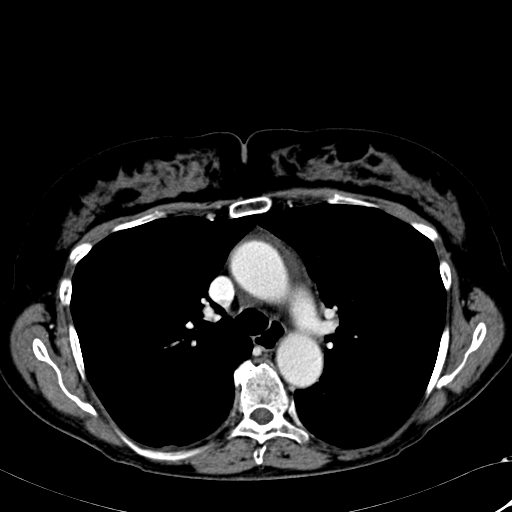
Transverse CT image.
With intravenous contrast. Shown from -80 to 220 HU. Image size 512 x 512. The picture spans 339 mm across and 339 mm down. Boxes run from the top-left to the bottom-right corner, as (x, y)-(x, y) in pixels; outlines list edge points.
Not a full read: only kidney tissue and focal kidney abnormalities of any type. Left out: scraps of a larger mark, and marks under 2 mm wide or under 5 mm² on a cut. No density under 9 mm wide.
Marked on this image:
No kidney is on this slice, which lies about 16 cm above the level of the kidney.